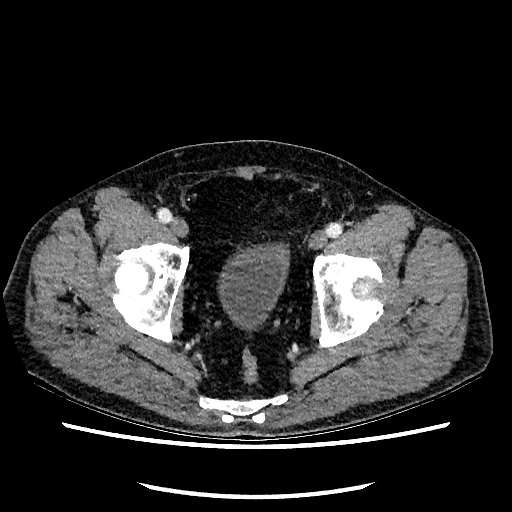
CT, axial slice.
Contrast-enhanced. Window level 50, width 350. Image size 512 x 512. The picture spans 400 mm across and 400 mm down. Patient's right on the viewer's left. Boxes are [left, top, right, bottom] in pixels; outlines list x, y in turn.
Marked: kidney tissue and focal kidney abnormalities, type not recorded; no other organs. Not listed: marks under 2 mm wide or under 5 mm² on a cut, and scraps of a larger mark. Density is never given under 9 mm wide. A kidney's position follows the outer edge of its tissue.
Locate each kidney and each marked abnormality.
The slice lies below the level of the kidneys, by roughly 16 cm; no kidney tissue is cut.